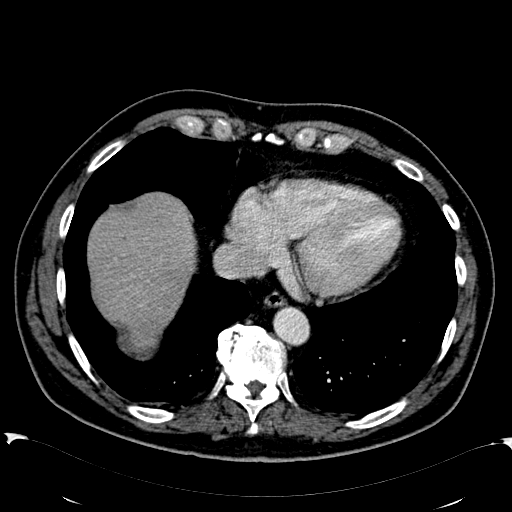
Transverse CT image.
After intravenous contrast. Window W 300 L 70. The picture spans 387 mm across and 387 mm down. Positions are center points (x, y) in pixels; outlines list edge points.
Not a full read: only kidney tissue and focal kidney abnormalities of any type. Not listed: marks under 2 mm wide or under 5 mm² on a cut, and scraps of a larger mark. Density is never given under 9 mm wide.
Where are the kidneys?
No kidney is on this slice, which lies about 5 cm above the level of the kidneys.
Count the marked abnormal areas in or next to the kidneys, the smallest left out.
None.